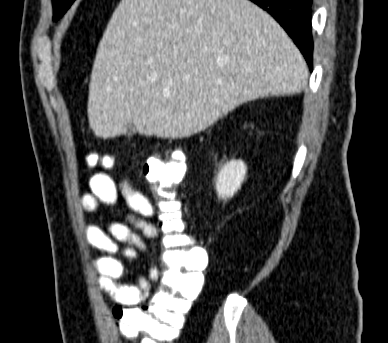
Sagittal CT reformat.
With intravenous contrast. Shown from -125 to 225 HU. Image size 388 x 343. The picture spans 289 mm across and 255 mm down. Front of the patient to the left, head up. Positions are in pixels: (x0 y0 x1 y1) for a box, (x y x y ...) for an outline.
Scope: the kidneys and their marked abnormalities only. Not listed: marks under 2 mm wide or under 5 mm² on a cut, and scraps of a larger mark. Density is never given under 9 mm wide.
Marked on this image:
Right kidney tissue: (214 157 248 198).
No lesion is recorded in the right kidney on this cut.